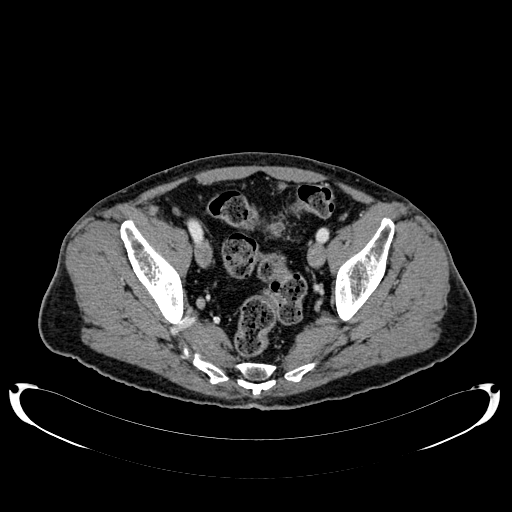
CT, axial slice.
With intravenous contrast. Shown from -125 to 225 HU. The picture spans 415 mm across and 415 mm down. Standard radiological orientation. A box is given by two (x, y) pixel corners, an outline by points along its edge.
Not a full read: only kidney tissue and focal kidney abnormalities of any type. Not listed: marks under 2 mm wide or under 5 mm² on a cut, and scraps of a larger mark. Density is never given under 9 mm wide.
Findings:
This slice is roughly 13 cm below the level of the kidneys and shows no kidney.